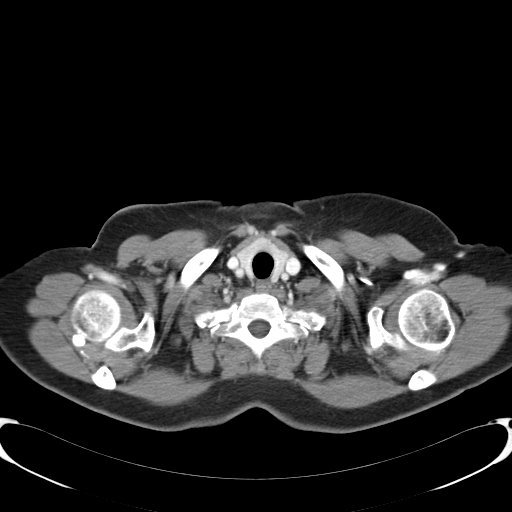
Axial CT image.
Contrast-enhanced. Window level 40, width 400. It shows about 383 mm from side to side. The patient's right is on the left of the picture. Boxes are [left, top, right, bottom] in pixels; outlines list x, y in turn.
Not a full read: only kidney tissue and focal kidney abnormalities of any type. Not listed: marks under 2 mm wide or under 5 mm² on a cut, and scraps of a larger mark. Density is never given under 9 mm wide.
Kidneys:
The slice lies above the level of the kidneys, by about 27 cm; no kidney tissue is cut.